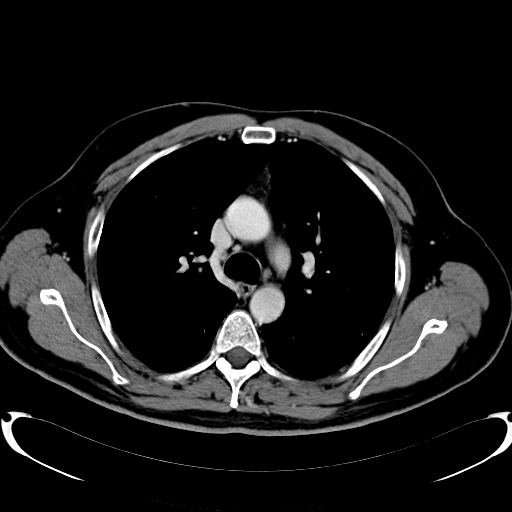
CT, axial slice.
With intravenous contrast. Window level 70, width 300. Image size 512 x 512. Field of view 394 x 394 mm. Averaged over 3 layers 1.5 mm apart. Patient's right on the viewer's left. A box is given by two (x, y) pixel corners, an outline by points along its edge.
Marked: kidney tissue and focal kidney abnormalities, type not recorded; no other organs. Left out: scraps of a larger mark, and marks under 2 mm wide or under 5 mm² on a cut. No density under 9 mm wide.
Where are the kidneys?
No kidney is on this slice, which lies roughly 17 cm above the level of the kidneys.
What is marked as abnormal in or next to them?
None.